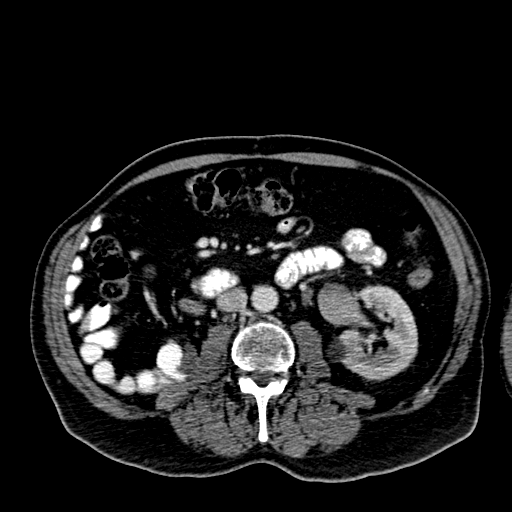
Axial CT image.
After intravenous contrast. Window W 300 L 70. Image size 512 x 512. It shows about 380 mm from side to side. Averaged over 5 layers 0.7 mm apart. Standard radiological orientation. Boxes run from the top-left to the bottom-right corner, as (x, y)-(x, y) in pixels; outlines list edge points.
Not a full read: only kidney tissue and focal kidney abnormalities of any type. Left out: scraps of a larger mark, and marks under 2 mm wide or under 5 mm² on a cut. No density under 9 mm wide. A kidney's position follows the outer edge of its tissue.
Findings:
The right kidney ends at about this level. Left kidney tissue: outline (377, 286) (391, 288) (400, 295) (407, 303) (407, 305) (410, 307) (411, 312) (414, 315) (416, 328) (418, 330) (418, 353) (415, 360) (402, 372) (386, 380) (369, 380) (354, 373) (347, 368) (341, 360) (346, 356) (347, 349) (343, 342) (337, 336) (346, 330) (358, 331) (363, 337) (363, 347) (373, 355) (379, 350) (386, 350) (389, 347) (391, 331) (393, 329) (393, 322) (390, 316) (384, 313) (378, 314) (373, 309) (368, 307) (373, 307) (374, 305) (371, 303) (364, 303) (364, 301) (361, 299) (359, 294) (366, 287).
18 by 15 mm focal abnormality of the left kidney, medial part, at (326, 336)-(348, 363); attenuation near -15 HU, hypodense to the adjacent parenchyma (85 HU).